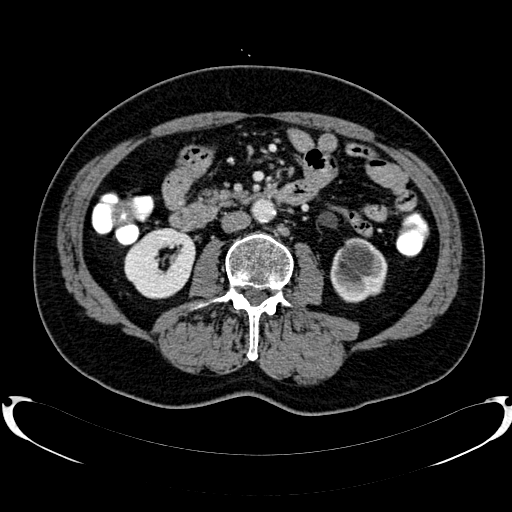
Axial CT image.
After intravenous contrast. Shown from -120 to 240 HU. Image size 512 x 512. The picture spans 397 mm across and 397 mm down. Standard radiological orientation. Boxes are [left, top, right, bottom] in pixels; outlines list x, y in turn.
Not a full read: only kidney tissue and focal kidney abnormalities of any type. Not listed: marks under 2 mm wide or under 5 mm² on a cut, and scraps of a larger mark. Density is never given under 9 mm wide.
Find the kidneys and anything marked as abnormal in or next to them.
Right kidney [123, 227, 198, 300]. The left renal parenchyma is at [330, 236, 389, 303], at the level of its lower third.
No focal abnormality is marked in either kidney on this image.